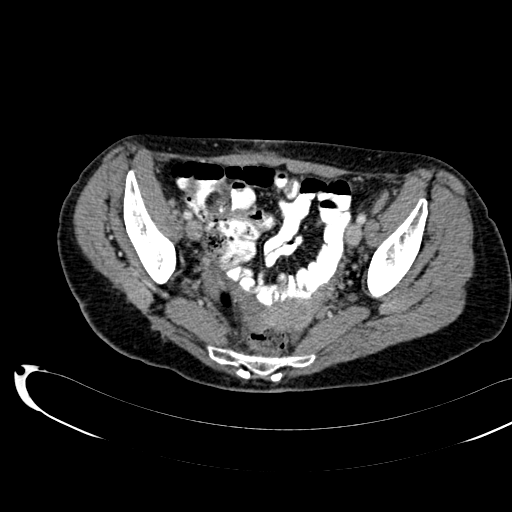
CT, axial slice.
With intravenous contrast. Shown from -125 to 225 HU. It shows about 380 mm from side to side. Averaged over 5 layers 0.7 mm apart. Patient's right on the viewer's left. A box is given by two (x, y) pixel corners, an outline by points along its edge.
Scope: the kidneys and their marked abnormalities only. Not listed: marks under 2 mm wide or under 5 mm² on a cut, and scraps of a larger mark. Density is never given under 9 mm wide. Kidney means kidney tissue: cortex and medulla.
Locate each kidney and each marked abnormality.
No kidney is on this slice, which lies roughly 15 cm below the level of the kidneys.